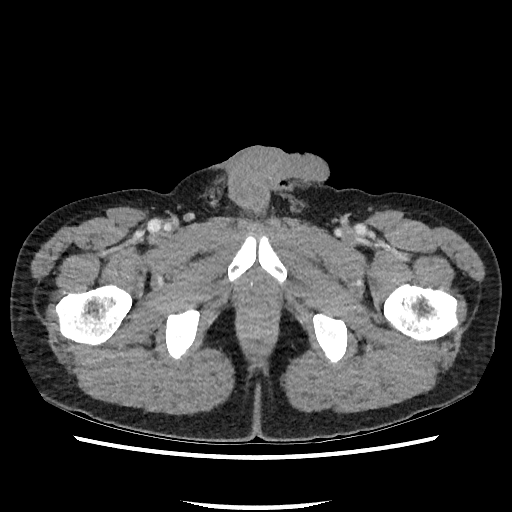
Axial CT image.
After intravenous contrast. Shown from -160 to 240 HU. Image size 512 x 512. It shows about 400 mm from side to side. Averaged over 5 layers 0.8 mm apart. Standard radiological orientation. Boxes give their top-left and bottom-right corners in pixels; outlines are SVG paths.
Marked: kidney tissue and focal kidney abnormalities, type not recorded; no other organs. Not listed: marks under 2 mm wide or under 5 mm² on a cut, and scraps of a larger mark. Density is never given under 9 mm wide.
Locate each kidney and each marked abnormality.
The slice lies below the level of the kidneys, by roughly 24 cm; no kidney tissue is cut.